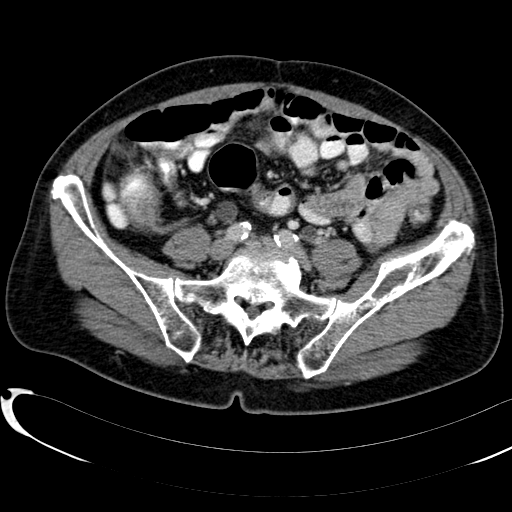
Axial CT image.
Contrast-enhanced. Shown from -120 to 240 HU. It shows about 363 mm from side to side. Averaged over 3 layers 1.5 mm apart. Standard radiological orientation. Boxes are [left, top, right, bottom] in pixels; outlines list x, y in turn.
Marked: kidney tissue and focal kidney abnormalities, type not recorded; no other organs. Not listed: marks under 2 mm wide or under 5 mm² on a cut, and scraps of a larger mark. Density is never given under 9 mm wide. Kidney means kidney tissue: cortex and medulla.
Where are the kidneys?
The slice lies below the level of the kidneys, by about 3 cm; no kidney tissue is cut.
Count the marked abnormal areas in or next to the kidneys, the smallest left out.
None.